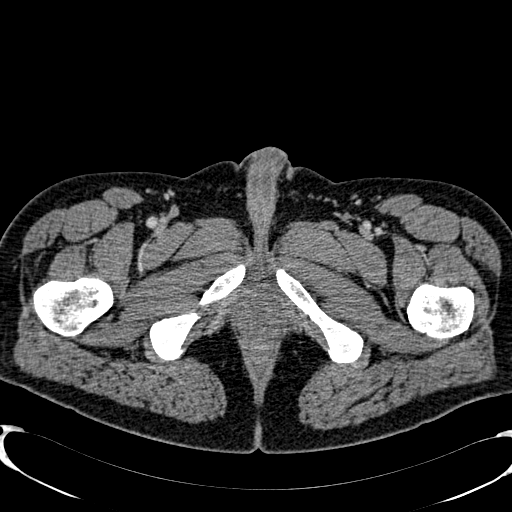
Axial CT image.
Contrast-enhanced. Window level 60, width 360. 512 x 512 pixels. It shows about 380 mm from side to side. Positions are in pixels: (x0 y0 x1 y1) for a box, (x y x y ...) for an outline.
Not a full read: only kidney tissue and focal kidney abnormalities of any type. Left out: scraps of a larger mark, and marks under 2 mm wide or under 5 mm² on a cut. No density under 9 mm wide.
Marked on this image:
The slice lies below the level of the kidneys, by about 27 cm; no kidney tissue is cut.